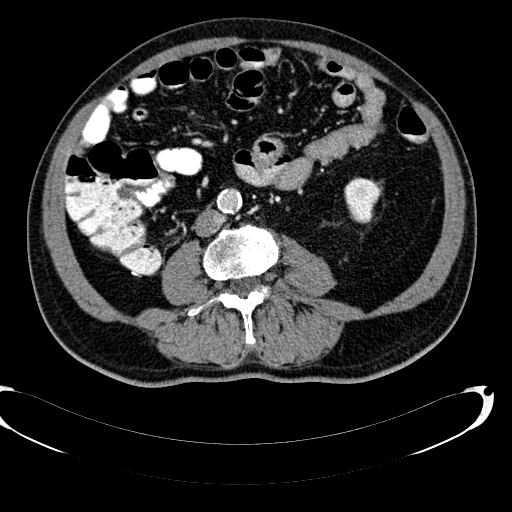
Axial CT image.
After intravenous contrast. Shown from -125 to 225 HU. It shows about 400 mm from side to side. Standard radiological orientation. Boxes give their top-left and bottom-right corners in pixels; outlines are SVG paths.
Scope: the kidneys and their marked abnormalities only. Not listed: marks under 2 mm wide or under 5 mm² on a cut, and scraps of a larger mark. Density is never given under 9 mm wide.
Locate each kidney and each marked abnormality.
No right kidney on this image. Left kidney tissue: x1=344 y1=176 x2=382 y2=225; the slice crosses its lower pole.
The left kidney shows no marked focal lesion here.